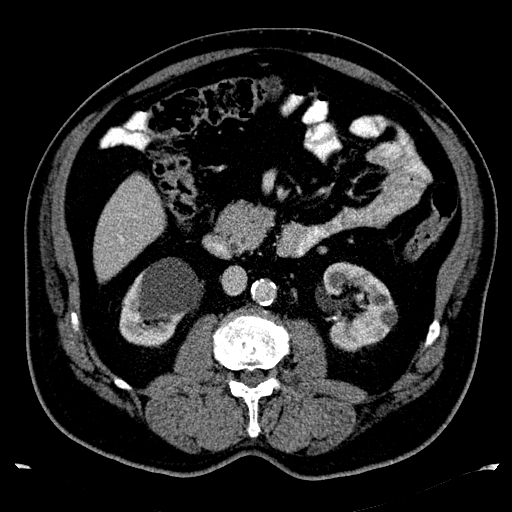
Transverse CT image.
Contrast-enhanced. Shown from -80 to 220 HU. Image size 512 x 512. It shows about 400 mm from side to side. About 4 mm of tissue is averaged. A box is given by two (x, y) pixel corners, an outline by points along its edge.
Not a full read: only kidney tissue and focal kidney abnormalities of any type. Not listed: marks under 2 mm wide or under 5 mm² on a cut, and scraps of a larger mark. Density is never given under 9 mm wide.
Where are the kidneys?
Right kidney tissue: outline (142, 274) (143, 276) (141, 292) (139, 297) (142, 308) (141, 310) (147, 316) (157, 316) (156, 319) (145, 320) (144, 323) (146, 325) (149, 327) (160, 327) (164, 323) (164, 321) (161, 318) (162, 315) (174, 314) (185, 311) (175, 322) (174, 329) (167, 341) (161, 346) (157, 347) (146, 347) (140, 345) (124, 337) (121, 332) (119, 333) (121, 310) (126, 306) (124, 300) (137, 278). Left kidney tissue: outline (337, 263) (346, 263) (366, 270) (367, 271) (365, 275) (367, 276) (371, 274) (378, 279) (388, 290) (393, 301) (393, 307) (383, 310) (379, 318) (379, 320) (382, 323) (382, 325) (385, 325) (390, 329) (387, 335) (382, 337) (384, 331) (381, 326) (378, 326) (374, 329) (374, 331) (381, 340) (356, 350) (349, 350) (339, 346) (333, 341) (331, 338) (331, 333) (335, 323) (349, 323) (365, 308) (367, 302) (365, 296) (357, 289) (351, 286) (343, 287) (347, 278) (346, 276) (341, 272) (335, 272) (329, 277) (330, 285) (336, 289) (342, 289) (337, 292) (336, 294) (331, 294) (327, 291) (324, 285) (324, 272) (333, 264); the slice crosses its interpolar region.
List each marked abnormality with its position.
Lesion of the right kidney, at (120, 302)-(127, 309); under 5 mm on this cut.
The right kidney has a lesion of 52 x 44 mm, anteromedial part, outline (171, 257) (186, 262) (192, 267) (196, 273) (198, 280) (198, 293) (196, 298) (193, 304) (183, 312) (175, 314) (165, 314) (162, 316) (155, 317) (146, 316) (141, 311) (142, 307) (139, 296) (141, 291) (143, 274) (156, 261); average density 10 HU, close to water in density, darker than the nearby kidney tissue (about 85 HU).
Lesion of the left kidney, anteromedial part, 14 x 13 mm, at (328, 271)-(348, 290); average density 35 HU, darker than the nearby kidney tissue (about 110 HU).
Left renal lesion, at (365, 323)-(370, 329); seen only at its margin on this cut.
The left kidney has a lesion of 12 x 10 mm, at (372, 293)-(389, 306); mean about 10 HU, near water density, darker than the nearby kidney tissue (about 105 HU).
The left kidney has a lesion of 9 x 7 mm, at (373, 325)-(385, 339).
The left kidney has a lesion of 17 x 15 mm, lateral part, at (378, 306)-(399, 330); about 25 HU inside, darker than the nearby kidney tissue (about 115 HU).